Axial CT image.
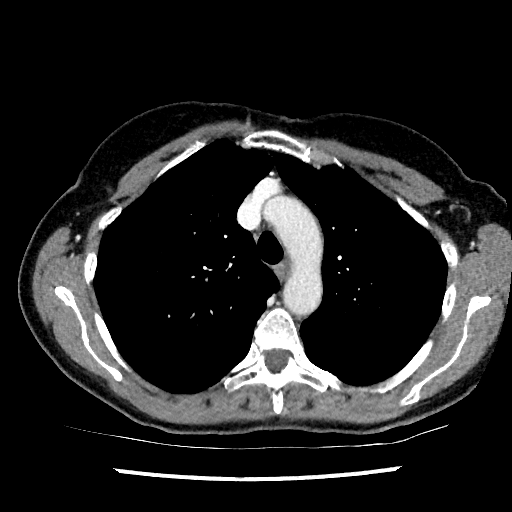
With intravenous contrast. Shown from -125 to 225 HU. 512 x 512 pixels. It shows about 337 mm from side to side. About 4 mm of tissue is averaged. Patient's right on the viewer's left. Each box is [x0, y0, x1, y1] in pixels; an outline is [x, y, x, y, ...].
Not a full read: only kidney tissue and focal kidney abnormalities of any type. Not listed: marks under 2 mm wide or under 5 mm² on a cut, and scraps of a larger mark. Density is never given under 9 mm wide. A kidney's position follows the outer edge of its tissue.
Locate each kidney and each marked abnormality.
This slice is about 20 cm above the level of the kidneys and shows no kidney.